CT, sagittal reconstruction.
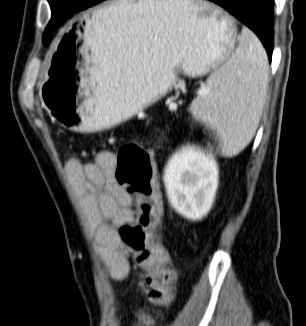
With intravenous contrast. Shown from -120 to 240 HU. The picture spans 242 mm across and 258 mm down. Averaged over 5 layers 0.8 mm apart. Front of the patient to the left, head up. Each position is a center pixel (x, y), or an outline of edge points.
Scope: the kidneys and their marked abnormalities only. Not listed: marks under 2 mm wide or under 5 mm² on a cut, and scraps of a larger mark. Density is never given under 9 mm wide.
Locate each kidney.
Left kidney tissue: outline (187, 145) (200, 148) (207, 154) (213, 156) (219, 168) (219, 186) (214, 204) (206, 216) (196, 221) (190, 221) (186, 219) (178, 214) (172, 208) (168, 200) (166, 187) (163, 181) (163, 173) (165, 171) (165, 167) (168, 160) (178, 150).
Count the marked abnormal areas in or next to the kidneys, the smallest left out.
None.
The left kidney shows no marked lesion here.